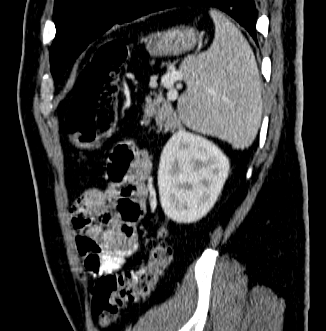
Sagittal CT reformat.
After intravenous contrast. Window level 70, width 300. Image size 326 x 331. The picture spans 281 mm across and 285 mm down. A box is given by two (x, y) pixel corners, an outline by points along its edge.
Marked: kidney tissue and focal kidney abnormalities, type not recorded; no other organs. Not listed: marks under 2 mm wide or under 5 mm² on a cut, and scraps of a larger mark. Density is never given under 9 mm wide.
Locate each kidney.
The left renal parenchyma is at (156, 127)-(232, 225).
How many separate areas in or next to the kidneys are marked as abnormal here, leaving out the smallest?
None.
The left kidney shows no marked focal lesion here.